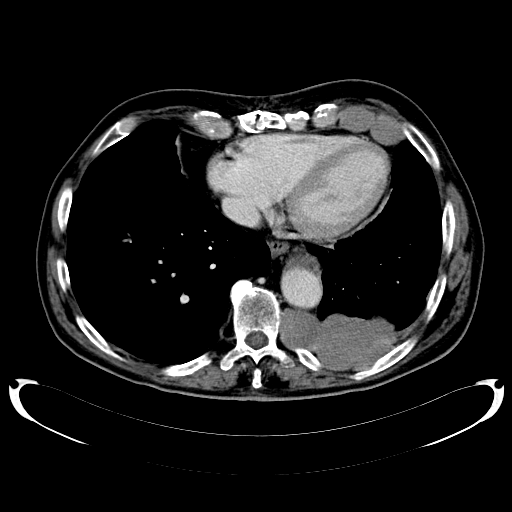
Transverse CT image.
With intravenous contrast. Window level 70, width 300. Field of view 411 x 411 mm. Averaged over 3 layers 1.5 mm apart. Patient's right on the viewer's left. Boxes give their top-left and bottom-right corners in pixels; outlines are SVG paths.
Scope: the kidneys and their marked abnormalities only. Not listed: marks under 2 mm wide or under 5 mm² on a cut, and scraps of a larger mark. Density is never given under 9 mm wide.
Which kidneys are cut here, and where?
The slice lies above the level of the kidneys, by roughly 7 cm; no kidney tissue is cut.
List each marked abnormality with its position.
None.